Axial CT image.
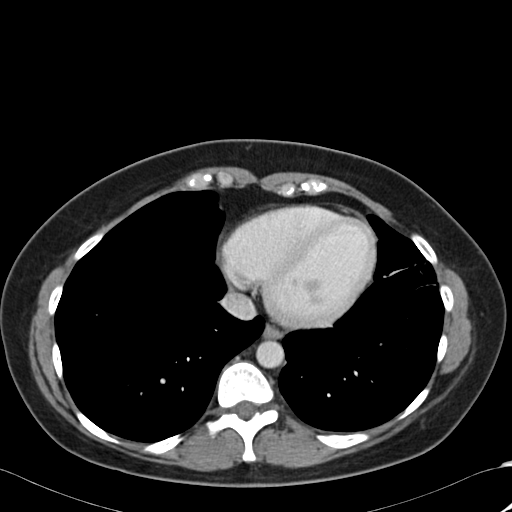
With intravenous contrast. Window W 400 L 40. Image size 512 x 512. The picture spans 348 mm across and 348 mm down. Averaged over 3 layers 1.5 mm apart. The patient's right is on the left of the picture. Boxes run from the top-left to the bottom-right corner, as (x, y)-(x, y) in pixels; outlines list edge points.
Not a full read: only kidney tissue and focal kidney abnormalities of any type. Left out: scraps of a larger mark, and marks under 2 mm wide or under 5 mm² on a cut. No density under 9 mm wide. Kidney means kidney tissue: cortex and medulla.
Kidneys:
The slice lies above the level of the kidneys, by roughly 5 cm; no kidney tissue is cut.